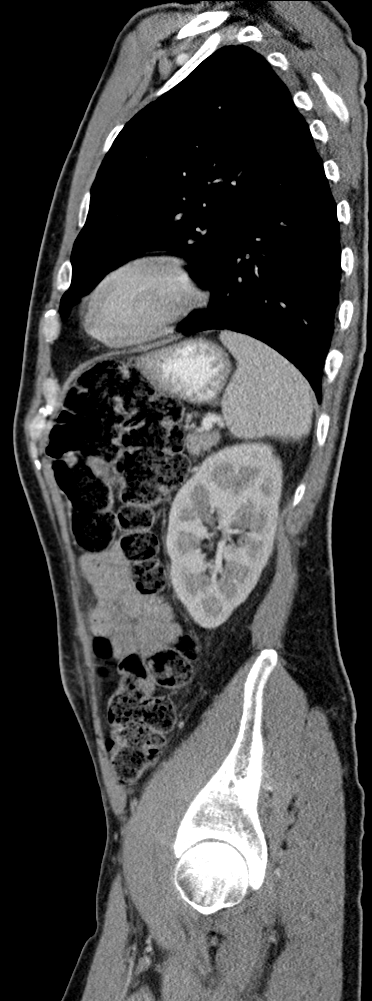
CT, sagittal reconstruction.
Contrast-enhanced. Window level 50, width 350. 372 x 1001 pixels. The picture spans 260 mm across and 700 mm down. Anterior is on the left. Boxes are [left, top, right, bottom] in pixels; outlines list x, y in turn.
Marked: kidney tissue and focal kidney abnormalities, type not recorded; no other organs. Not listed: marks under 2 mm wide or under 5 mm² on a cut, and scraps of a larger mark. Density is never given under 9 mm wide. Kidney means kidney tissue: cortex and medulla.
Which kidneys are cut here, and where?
Left kidney tissue: outline [246, 443, 268, 444, 273, 450, 274, 455, 279, 460, 281, 465, 282, 493, 279, 502, 278, 522, 276, 525, 275, 540, 273, 542, 273, 549, 268, 563, 263, 569, 257, 584, 246, 600, 232, 613, 228, 620, 223, 624, 215, 630, 206, 630, 198, 625, 189, 615, 186, 608, 177, 597, 170, 580, 171, 561, 166, 551, 166, 534, 169, 524, 169, 514, 173, 501, 178, 491, 207, 457, 213, 453, 226, 449, 228, 447].
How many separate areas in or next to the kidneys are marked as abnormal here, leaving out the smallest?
None.
No focal abnormality is marked in the left kidney on this image.